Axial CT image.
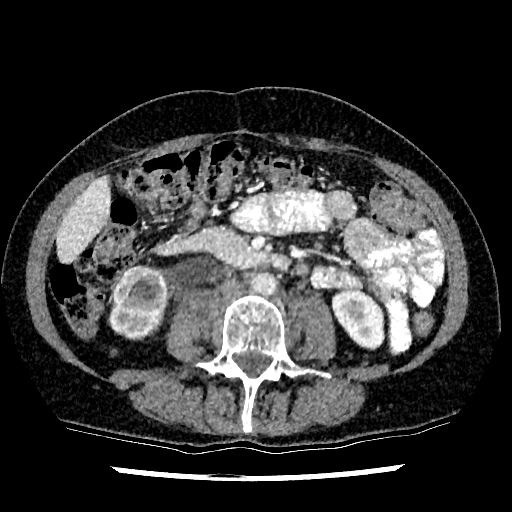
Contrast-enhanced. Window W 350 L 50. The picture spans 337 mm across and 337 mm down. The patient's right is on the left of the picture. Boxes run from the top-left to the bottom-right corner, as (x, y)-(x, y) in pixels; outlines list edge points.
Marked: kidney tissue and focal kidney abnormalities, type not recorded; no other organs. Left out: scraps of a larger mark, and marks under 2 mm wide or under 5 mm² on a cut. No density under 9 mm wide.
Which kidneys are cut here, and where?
The right renal parenchyma is at (109, 265)-(171, 342); the slice crosses its lower pole. Left kidney (331, 290)-(385, 351), cut through its lower pole.
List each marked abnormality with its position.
No abnormality is recorded in either kidney on this cut.